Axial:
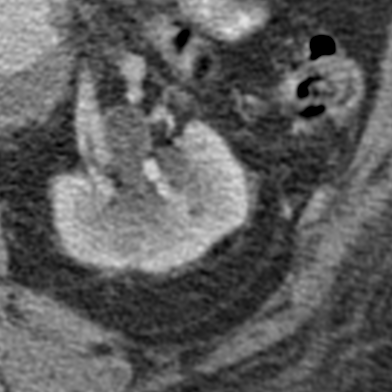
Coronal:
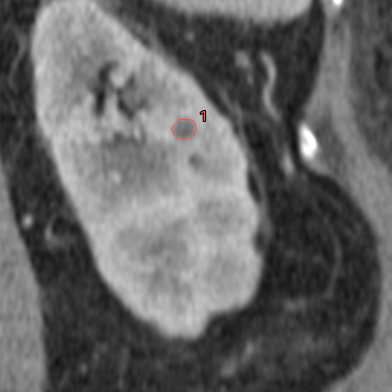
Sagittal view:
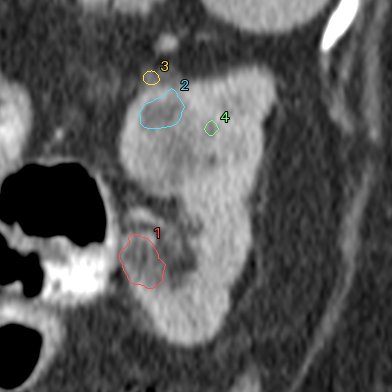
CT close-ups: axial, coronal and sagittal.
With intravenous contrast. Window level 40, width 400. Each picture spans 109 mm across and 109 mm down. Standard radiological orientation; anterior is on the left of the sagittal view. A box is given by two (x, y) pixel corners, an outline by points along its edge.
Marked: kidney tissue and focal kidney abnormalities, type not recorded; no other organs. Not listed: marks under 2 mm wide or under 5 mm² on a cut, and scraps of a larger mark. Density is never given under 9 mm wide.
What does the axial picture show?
Left kidney (46, 120)-(254, 276), cut through its interpolar region.
- Lesion of the left kidney, at (187, 200)-(203, 221); under 5 mm on this cut.
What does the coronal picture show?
Left kidney tissue: (28, 0)-(267, 345).
1. 0.6 x 0.4 cm lesion of the left kidney, lateral interpolar region.
Marked but not outlined on the picture:
Lesion of the left kidney, at (188, 152)-(202, 166); under 5 mm on this cut.
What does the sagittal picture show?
Left kidney tissue: outline (243, 67) (260, 67) (268, 71) (275, 83) (273, 107) (265, 123) (265, 152) (262, 168) (250, 206) (253, 218) (253, 244) (240, 277) (229, 286) (229, 309) (221, 329) (209, 342) (190, 348) (177, 347) (161, 341) (156, 336) (130, 285) (142, 283) (151, 287) (161, 280) (161, 274) (164, 270) (174, 277) (181, 277) (184, 274) (193, 264) (187, 227) (182, 217) (181, 206) (173, 195) (153, 191) (130, 180) (121, 157) (122, 131) (129, 107) (136, 102) (139, 95) (150, 84) (170, 79) (192, 81) (197, 78) (210, 78).
1. Lesion of the left kidney, anterior lower pole, 1.5 x 1.0 cm.
2. Lesion of the left kidney, anterior part, 1.2 x 0.9 cm.
3. Left renal lesion, smaller than 5 mm in this plane.
4. Left renal lesion, under 5 mm on this cut.
Marked but not outlined on the picture:
Lesion of the left kidney, at (203, 151)-(220, 166); under 5 mm on this cut.
The lesion at (187, 200)-(203, 221) (axial), (188, 152)-(202, 166) (coronal) and (203, 151)-(220, 166) (sagittal) is one and the same: left kidney, lateral interpolar region, axial size under 5 mm.